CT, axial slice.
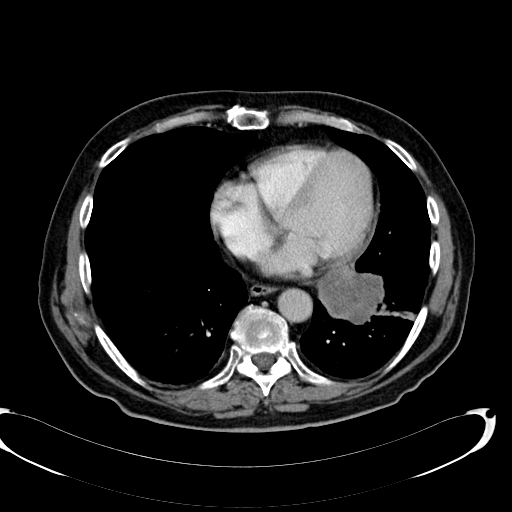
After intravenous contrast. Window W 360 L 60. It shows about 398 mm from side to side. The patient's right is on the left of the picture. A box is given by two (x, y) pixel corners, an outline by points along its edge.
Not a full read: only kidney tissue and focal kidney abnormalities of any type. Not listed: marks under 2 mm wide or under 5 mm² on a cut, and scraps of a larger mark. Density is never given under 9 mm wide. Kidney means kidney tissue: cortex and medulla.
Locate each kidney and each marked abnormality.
No kidney is on this slice, which lies about 9 cm above the level of the kidneys.